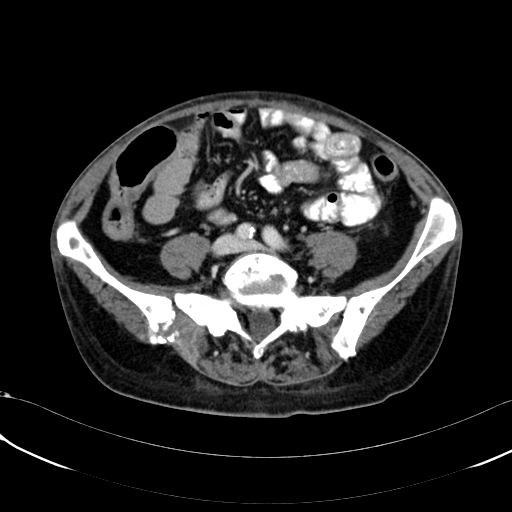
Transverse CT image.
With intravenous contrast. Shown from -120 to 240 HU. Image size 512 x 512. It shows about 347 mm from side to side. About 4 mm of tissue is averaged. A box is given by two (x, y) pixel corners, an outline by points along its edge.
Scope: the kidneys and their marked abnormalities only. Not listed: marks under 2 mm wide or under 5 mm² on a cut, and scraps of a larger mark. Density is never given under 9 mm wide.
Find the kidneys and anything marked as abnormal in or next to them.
This slice is about 3 cm below the level of the kidneys and shows no kidney.